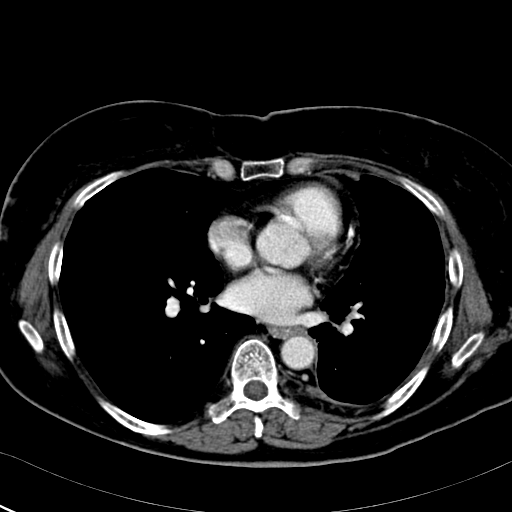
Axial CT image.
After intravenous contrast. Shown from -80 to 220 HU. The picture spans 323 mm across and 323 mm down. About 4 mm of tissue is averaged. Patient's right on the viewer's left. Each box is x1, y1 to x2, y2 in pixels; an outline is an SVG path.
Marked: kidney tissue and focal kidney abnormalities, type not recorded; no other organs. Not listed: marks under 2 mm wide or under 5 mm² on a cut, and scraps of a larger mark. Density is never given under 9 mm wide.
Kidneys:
No kidney is on this slice, which lies roughly 12 cm above the level of the kidneys.